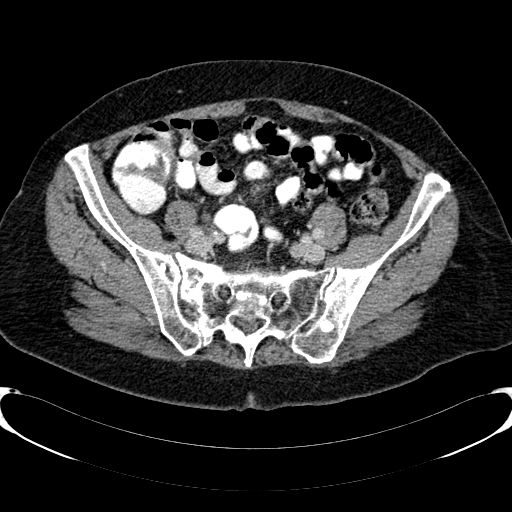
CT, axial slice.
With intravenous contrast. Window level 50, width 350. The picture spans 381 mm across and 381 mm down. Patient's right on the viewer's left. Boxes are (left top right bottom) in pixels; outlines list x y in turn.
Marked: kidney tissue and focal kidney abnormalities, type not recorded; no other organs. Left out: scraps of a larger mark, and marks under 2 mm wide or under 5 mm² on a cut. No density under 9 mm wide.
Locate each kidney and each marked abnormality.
This slice is roughly 5 cm below the level of the kidneys and shows no kidney.